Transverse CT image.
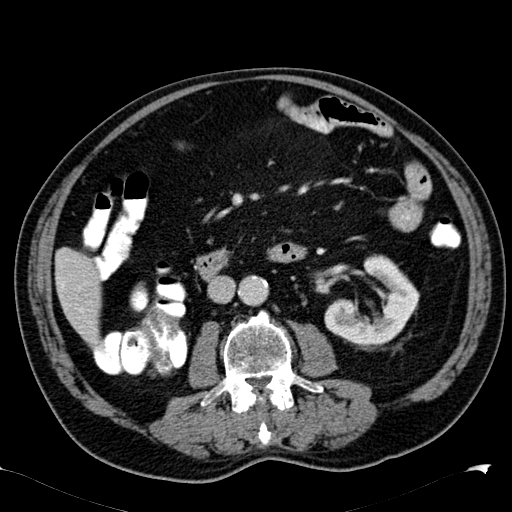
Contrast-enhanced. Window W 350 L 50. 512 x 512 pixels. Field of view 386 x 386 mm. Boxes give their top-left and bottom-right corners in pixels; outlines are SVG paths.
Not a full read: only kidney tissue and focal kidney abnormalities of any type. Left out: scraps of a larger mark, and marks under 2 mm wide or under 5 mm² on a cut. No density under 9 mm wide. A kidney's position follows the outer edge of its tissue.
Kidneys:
The right kidney is absent. Left kidney tissue: x1=323 y1=254 x2=420 y2=347, cut through its middle third.
The left kidney shows no marked abnormality here.